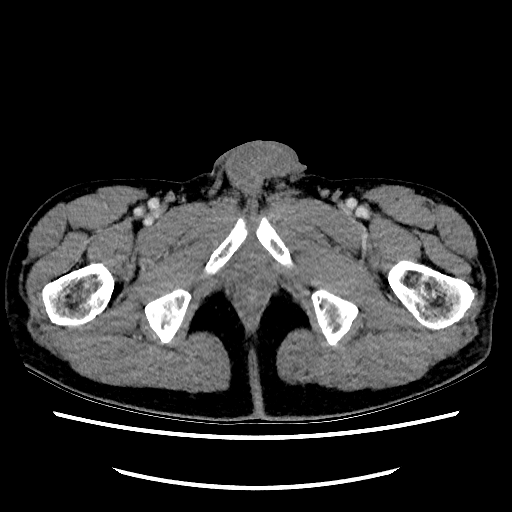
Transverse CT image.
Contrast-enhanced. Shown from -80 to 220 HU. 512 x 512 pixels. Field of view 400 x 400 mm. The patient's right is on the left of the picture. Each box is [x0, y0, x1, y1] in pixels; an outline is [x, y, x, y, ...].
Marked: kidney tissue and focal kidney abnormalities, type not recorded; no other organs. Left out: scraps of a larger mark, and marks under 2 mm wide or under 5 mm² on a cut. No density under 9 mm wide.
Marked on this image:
No kidney is on this slice, which lies about 24 cm below the level of the kidneys.